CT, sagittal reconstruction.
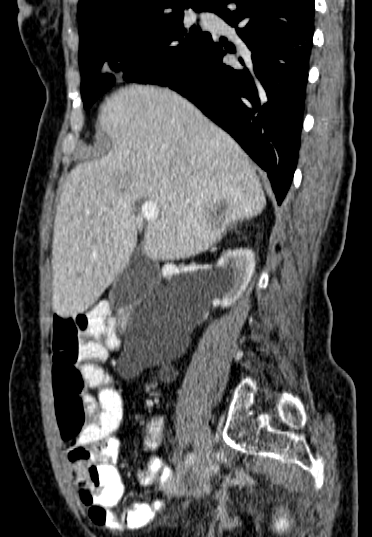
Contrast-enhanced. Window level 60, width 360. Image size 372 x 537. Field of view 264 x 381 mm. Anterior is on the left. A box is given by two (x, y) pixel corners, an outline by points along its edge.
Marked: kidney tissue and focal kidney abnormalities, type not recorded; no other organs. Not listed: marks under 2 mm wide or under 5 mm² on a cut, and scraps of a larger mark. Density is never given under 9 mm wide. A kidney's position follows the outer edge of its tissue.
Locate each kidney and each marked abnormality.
Right kidney tissue: outline (235, 248) (250, 248) (255, 256) (255, 268) (248, 281) (249, 287) (243, 291) (242, 296) (235, 302) (230, 305) (216, 307) (214, 303) (218, 300) (223, 300) (227, 292) (235, 287) (232, 285) (229, 278) (231, 275) (237, 274) (236, 273) (230, 273) (236, 269) (235, 267) (228, 267) (226, 269) (221, 269) (218, 261) (229, 250) (233, 250).
No focal abnormality is marked in the right kidney on this image.